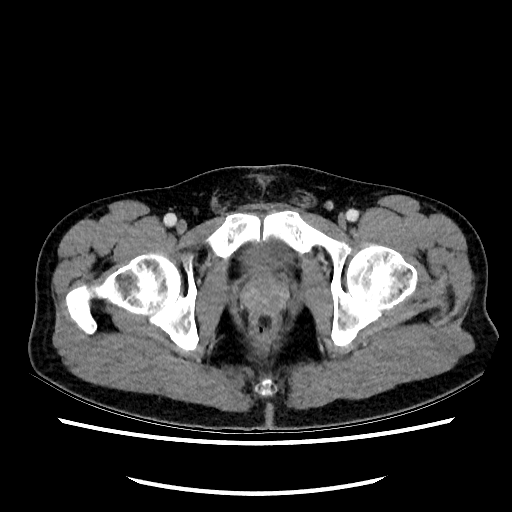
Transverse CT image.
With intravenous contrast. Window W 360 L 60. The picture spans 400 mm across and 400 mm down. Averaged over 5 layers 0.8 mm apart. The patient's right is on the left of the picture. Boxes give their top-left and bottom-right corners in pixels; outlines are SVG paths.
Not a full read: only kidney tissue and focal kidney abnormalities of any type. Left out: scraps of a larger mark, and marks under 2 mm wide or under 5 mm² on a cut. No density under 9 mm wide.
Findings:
The slice lies below the level of the kidneys, by about 20 cm; no kidney tissue is cut.